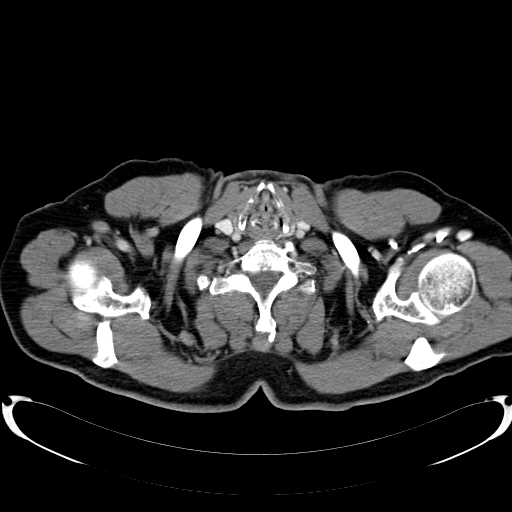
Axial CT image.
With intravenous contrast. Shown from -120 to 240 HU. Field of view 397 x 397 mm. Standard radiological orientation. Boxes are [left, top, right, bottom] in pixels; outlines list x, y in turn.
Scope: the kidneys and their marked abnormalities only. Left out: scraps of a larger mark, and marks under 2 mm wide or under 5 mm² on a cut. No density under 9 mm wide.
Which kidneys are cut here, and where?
No kidney is on this slice, which lies roughly 29 cm above the level of the kidneys.
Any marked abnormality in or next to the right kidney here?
No.
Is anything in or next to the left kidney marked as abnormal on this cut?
No.